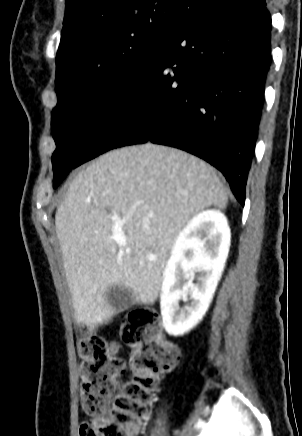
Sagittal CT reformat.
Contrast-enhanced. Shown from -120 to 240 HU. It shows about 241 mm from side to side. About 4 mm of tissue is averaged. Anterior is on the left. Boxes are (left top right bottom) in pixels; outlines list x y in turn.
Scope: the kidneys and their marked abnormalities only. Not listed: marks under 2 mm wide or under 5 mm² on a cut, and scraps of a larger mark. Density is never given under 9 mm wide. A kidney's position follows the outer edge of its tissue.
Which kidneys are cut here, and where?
Right kidney tissue: outline (206 210 220 211 225 215 229 223 231 230 231 243 229 246 228 256 224 262 225 267 217 285 212 302 201 320 187 333 179 336 173 336 167 333 165 330 160 308 160 298 162 295 165 265 180 231 198 214).
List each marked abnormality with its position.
The right kidney shows no marked focal abnormality here.